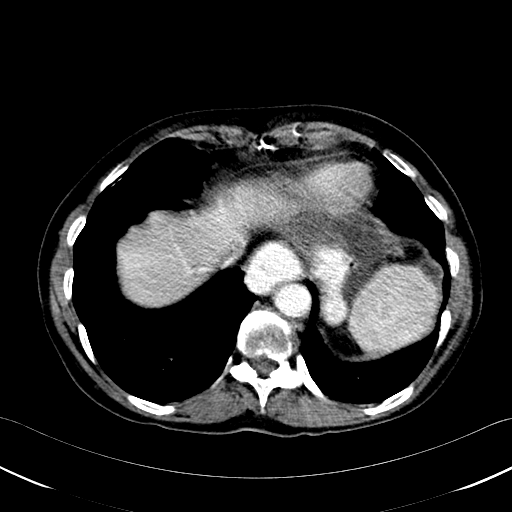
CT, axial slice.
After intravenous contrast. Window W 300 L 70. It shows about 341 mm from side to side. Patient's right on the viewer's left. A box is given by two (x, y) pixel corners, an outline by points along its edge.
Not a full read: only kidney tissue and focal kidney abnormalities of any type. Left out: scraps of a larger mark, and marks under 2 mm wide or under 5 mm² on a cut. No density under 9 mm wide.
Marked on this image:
The slice lies above the level of the kidneys, by about 3 cm; no kidney tissue is cut.